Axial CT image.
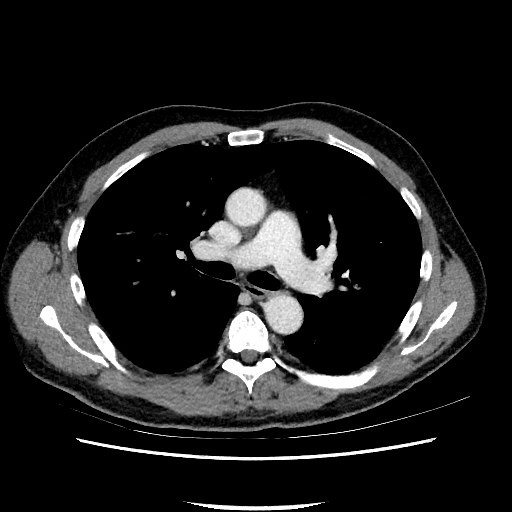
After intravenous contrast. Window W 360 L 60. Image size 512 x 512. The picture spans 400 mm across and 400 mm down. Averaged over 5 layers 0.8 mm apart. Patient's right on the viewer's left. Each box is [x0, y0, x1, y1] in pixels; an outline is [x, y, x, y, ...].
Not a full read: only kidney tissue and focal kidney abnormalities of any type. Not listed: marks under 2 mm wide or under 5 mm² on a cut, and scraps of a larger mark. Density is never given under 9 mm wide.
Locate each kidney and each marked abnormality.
This slice is roughly 16 cm above the level of the kidneys and shows no kidney.